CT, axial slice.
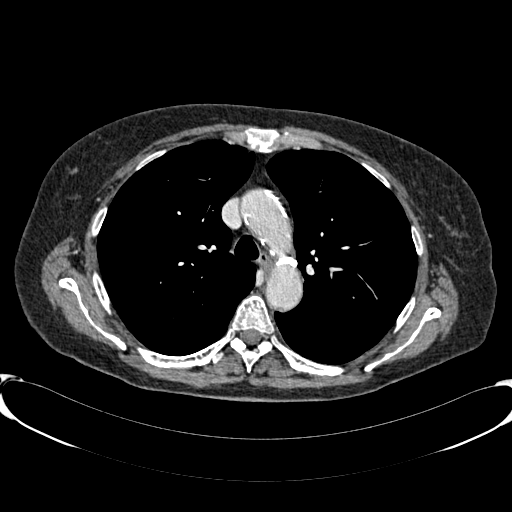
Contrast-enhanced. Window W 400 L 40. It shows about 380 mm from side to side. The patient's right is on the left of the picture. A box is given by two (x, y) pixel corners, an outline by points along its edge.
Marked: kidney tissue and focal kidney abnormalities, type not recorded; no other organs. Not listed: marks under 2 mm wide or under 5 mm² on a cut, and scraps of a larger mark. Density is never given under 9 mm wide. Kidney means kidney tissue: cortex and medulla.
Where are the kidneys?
This slice is roughly 21 cm above the level of the kidney and shows no kidney.
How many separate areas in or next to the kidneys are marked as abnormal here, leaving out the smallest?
None.